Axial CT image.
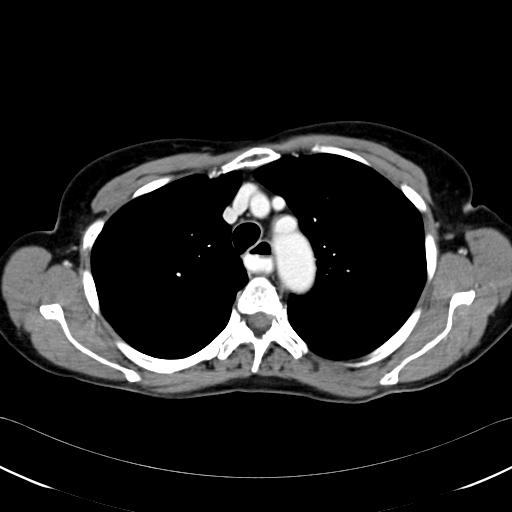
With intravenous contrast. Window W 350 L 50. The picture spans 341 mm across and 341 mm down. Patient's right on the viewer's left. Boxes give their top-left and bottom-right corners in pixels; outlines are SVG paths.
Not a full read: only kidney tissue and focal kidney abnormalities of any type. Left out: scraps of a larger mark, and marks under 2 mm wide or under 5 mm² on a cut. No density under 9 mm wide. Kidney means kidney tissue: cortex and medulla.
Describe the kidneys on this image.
No kidney is on this slice, which lies roughly 17 cm above the level of the kidneys.